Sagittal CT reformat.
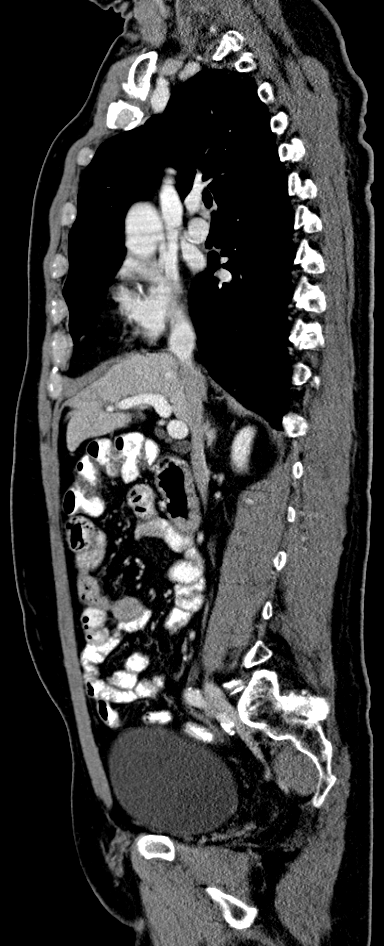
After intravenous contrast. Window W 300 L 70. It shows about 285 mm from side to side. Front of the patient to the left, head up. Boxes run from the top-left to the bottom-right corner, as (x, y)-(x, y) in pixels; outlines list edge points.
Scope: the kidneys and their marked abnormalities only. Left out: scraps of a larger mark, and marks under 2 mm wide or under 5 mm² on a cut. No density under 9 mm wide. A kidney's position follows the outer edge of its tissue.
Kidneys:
The right renal parenchyma is at (230, 425)-(256, 471).
No focal abnormality is marked in the right kidney on this image.